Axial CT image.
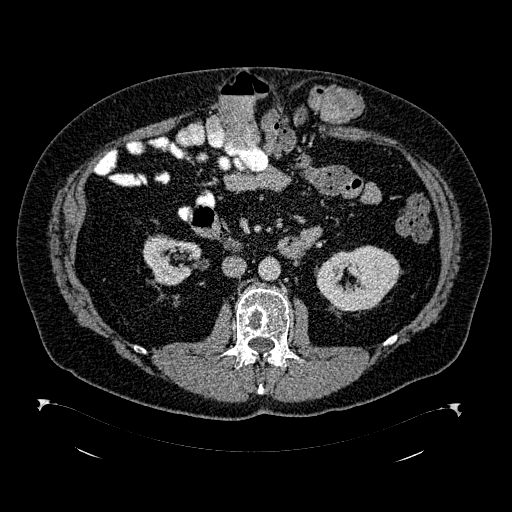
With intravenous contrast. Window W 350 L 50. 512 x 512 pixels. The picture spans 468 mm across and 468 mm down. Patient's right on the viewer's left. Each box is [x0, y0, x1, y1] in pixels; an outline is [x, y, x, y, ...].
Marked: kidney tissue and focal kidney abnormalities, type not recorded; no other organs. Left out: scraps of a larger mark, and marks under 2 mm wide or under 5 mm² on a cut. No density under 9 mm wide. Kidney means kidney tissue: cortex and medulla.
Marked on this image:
Right kidney tissue: outline [154, 237, 165, 237, 173, 240, 192, 242, 200, 248, 201, 256, 197, 260, 186, 252, 178, 248, 168, 248, 162, 253, 163, 256, 173, 266, 185, 264, 190, 268, 190, 275, 183, 281, 176, 284, 163, 285, 157, 282, 154, 278, 151, 269, 144, 260, 145, 244, 150, 238]. Left kidney tissue: outline [360, 246, 379, 247, 393, 255, 398, 262, 399, 278, 385, 297, 371, 309, 359, 312, 343, 312, 335, 308, 318, 288, 318, 272, 326, 260, 335, 253, 342, 250, 349, 251].
No focal lesion is recorded in either kidney on this cut.